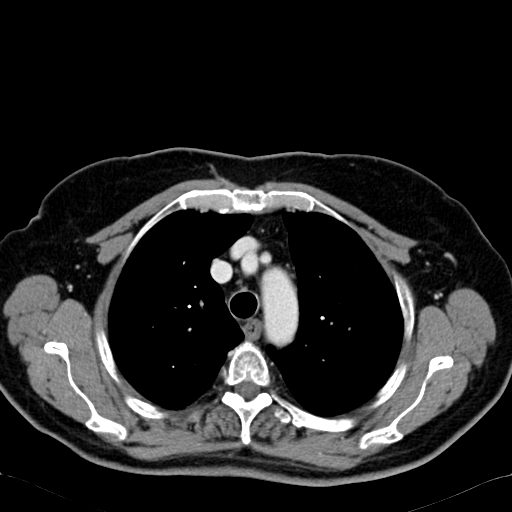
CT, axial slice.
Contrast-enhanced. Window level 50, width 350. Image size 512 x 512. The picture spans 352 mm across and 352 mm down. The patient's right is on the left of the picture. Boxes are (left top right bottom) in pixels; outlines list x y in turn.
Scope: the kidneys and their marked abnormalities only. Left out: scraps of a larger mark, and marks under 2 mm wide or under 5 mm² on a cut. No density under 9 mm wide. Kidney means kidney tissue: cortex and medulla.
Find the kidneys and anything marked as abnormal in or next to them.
The slice lies above the level of the kidney, by roughly 20 cm; no kidney tissue is cut.